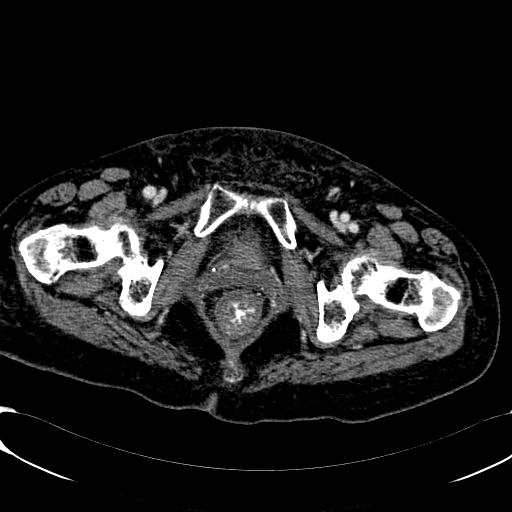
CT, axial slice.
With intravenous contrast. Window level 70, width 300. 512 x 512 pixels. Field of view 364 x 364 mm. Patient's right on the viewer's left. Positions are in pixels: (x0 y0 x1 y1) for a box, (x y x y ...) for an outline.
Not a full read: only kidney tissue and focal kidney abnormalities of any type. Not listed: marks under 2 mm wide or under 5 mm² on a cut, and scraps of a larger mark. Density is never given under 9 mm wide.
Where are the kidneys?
The slice lies below the level of the kidneys, by about 17 cm; no kidney tissue is cut.
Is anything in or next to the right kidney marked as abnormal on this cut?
No.
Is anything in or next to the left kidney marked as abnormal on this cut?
No.